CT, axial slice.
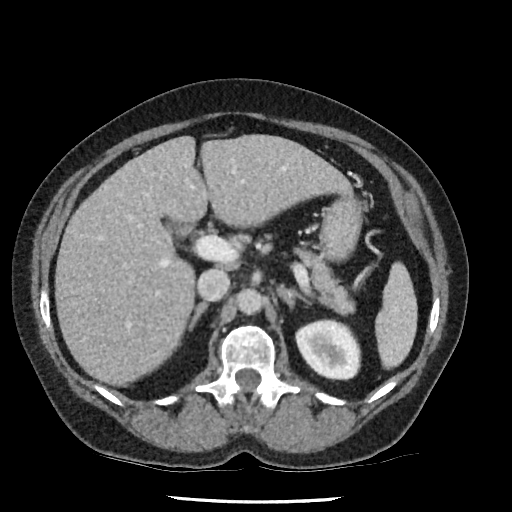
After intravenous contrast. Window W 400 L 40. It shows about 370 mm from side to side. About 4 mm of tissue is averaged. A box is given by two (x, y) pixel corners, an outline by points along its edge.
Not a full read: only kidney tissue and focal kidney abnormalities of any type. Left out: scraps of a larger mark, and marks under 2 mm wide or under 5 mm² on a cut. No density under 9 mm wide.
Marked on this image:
No right kidney on this image. Left kidney tissue: (293, 319)-(361, 382), cut through its upper pole.
No focal abnormality is recorded in the left kidney on this cut.